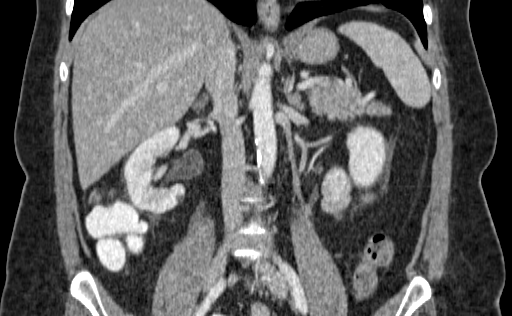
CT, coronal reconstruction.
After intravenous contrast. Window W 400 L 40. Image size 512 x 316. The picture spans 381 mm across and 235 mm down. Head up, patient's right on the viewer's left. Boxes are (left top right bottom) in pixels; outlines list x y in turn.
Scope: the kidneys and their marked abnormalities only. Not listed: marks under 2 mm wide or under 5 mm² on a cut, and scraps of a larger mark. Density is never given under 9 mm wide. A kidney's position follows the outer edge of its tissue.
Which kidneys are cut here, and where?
The right renal parenchyma is at (123 123 187 216). Left kidney tissue: (345 127 388 189).
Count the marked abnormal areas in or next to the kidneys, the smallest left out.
One.
8 x 7 mm focal abnormality of the right kidney, medial part, at (175 195 186 207).
The left kidney shows no marked focal abnormality here.